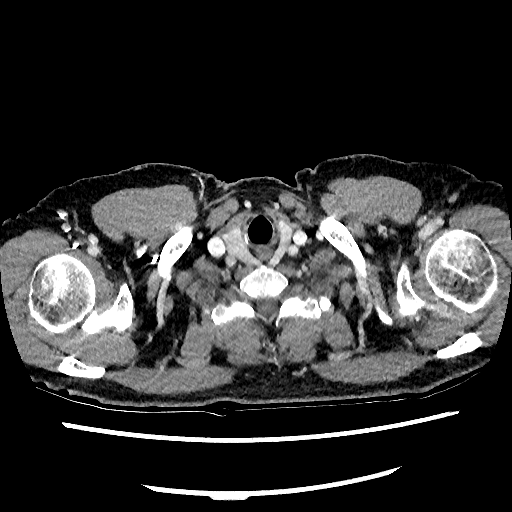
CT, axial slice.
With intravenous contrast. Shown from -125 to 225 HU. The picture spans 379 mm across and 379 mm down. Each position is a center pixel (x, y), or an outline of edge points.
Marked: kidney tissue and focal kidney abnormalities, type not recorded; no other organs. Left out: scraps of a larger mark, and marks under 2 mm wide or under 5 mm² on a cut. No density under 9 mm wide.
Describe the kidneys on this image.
This slice is about 29 cm above the level of the kidneys and shows no kidney.